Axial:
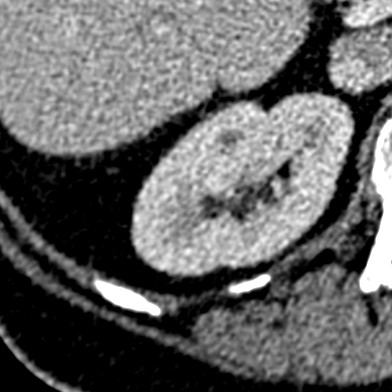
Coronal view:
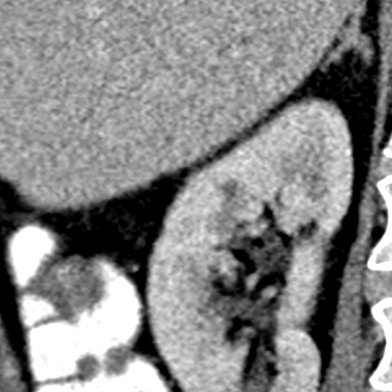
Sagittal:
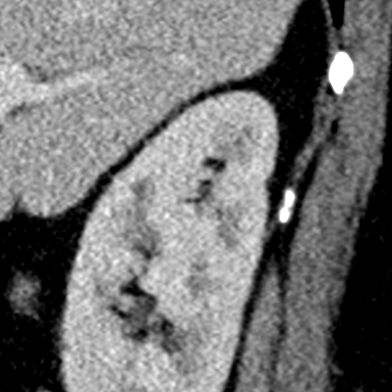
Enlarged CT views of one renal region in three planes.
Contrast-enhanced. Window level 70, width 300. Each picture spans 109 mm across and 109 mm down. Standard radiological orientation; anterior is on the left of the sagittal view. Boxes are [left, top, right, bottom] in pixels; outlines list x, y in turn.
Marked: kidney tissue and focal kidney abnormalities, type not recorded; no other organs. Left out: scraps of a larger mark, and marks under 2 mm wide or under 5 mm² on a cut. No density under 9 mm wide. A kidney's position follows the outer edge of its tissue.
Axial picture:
Right kidney tissue: [129, 89, 357, 281].
- 7 mm focal lesion of the right kidney, anterior part, at [214, 128, 241, 149].
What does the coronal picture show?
Right kidney tissue: [143, 96, 357, 391] (cut off by the picture's edge).
Right renal focal lesion, lateral part, at [214, 182, 240, 197].
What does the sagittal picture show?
Right kidney [54, 87, 284, 391] (partly outside the picture).
Right renal focal lesion, at [128, 182, 147, 196]; smaller than 5 mm in this plane.
Axial [214, 128, 241, 149], coronal [214, 182, 240, 197] and sagittal [128, 182, 147, 196] show the same focal lesion: right kidney, anterior part, at the junction of the mid portion and upper pole, 7 mm on the axial cut.